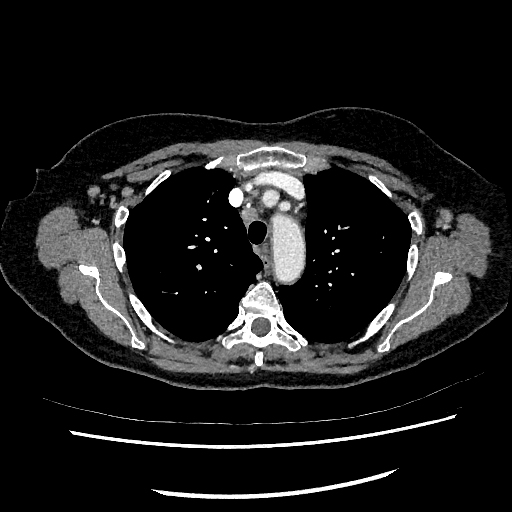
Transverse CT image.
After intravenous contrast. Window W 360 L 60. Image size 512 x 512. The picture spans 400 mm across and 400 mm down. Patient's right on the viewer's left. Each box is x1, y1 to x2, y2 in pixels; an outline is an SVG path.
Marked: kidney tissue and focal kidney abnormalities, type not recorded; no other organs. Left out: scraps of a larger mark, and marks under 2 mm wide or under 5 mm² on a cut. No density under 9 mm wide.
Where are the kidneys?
This slice is about 18 cm above the level of the kidneys and shows no kidney.
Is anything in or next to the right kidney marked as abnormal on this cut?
No.
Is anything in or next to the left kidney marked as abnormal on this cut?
No.